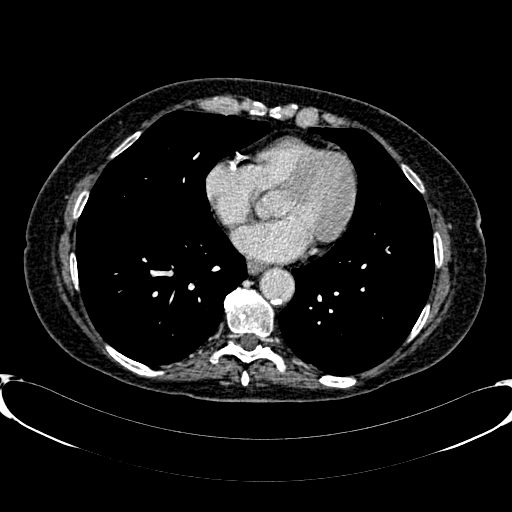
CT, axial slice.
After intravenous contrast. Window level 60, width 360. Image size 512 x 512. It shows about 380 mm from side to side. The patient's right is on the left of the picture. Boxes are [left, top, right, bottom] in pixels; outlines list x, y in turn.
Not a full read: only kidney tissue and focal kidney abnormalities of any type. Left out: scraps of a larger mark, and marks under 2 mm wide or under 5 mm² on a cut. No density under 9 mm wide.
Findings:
This slice is about 12 cm above the level of the kidney and shows no kidney.